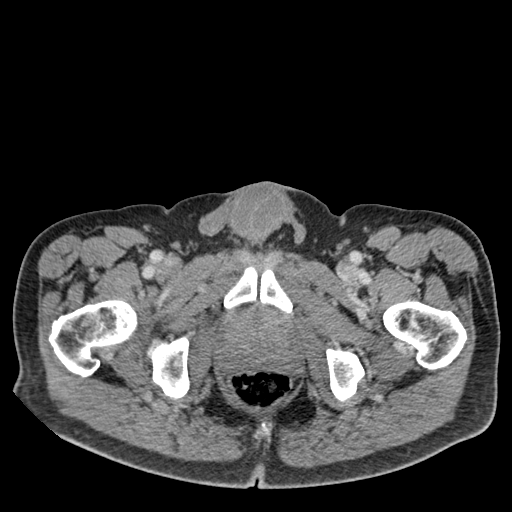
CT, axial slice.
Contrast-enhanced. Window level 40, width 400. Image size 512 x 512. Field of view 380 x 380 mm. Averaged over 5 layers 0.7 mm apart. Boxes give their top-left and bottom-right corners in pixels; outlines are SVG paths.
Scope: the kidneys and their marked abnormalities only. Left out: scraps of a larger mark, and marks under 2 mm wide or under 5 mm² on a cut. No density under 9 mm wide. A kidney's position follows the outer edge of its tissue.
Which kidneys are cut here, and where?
The slice lies below the level of the kidney, by roughly 19 cm; no kidney tissue is cut.
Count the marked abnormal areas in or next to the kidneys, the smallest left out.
None.